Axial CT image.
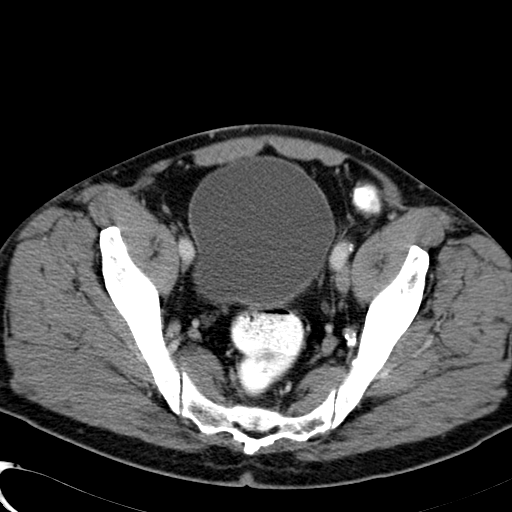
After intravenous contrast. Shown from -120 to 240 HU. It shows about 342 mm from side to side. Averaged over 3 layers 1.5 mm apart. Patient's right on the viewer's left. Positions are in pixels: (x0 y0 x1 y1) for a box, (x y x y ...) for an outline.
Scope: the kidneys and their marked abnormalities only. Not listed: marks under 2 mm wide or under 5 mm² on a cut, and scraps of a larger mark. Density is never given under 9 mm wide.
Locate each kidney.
This slice is roughly 10 cm below the level of the kidneys and shows no kidney.
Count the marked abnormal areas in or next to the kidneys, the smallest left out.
None.